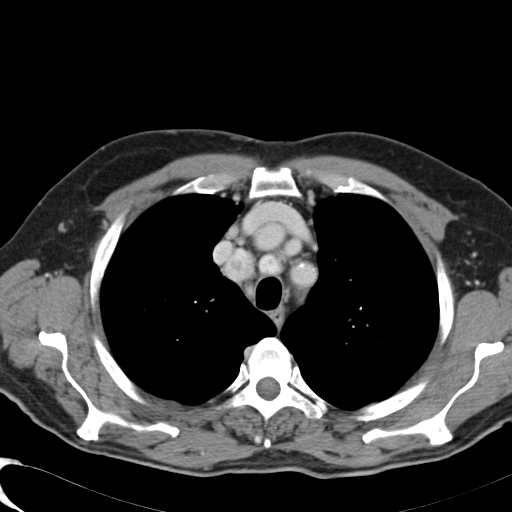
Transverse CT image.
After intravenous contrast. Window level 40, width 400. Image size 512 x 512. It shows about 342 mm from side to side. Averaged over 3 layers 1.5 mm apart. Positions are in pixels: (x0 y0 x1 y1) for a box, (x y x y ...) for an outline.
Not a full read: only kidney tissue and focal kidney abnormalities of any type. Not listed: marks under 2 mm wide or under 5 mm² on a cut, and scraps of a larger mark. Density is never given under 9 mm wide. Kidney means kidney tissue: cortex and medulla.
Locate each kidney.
This slice is about 22 cm above the level of the kidneys and shows no kidney.
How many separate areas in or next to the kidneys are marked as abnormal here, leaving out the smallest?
None.